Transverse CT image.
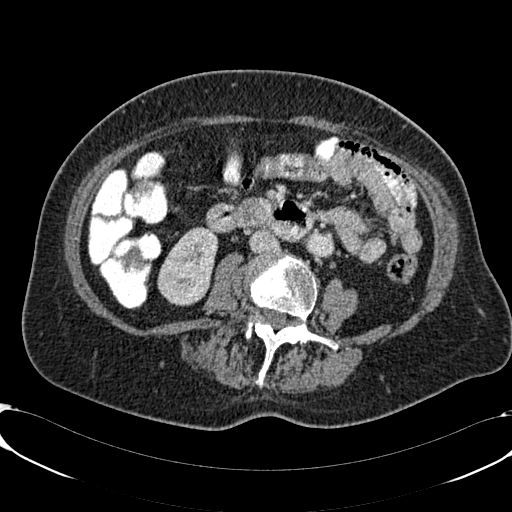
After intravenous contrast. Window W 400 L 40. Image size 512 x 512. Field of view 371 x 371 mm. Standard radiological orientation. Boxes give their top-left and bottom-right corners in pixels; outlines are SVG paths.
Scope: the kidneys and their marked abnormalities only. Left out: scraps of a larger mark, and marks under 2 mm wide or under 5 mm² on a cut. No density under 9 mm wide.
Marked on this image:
The right renal parenchyma is at x1=154 y1=226 x2=220 y2=308, at the level of its lower pole. The left kidney is not seen on this cut.
No focal abnormality is marked in the right kidney on this image.